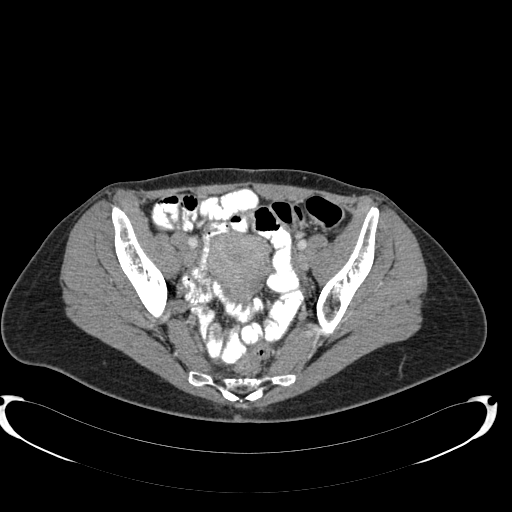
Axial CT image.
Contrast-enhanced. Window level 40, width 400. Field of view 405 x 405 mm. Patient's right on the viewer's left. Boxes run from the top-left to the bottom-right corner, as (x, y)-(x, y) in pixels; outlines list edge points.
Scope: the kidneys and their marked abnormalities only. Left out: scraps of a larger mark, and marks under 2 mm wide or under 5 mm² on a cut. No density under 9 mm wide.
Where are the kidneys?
The slice lies below the level of the kidney, by about 12 cm; no kidney tissue is cut.
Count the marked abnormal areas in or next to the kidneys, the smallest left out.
None.